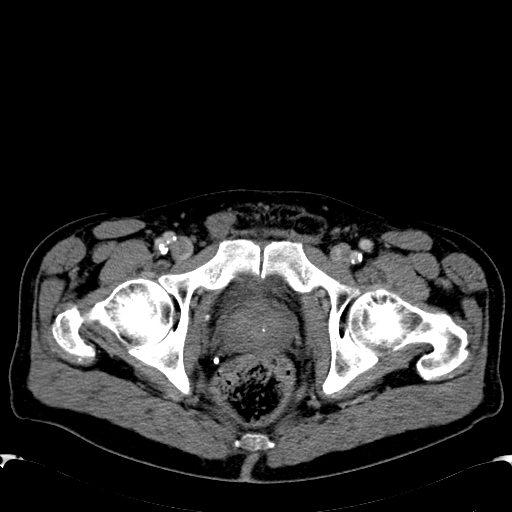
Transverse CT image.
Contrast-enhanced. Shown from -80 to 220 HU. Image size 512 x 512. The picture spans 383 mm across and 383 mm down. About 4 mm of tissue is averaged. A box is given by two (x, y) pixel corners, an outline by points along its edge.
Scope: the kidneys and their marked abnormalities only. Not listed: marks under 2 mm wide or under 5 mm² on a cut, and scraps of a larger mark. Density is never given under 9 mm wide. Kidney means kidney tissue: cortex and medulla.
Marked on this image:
The slice lies below the level of the kidneys, by roughly 18 cm; no kidney tissue is cut.